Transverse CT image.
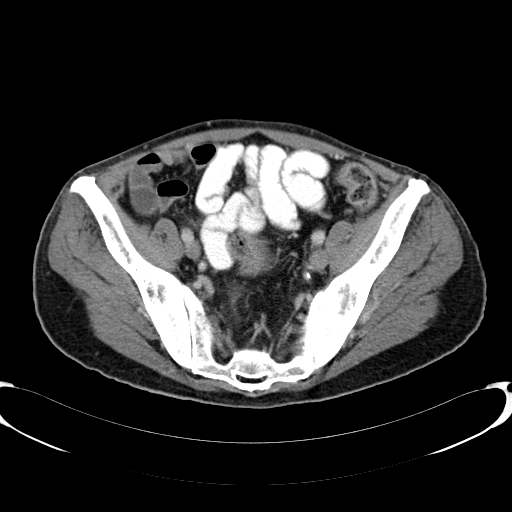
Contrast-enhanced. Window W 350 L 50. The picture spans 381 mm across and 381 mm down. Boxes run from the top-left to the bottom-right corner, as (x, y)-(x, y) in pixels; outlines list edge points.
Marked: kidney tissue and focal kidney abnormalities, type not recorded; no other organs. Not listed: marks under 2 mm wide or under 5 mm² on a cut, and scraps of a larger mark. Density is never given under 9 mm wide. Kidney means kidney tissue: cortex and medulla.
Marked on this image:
This slice is roughly 12 cm below the level of the kidneys and shows no kidney.